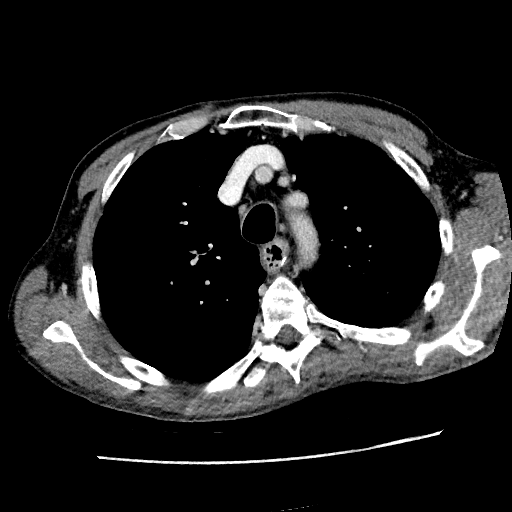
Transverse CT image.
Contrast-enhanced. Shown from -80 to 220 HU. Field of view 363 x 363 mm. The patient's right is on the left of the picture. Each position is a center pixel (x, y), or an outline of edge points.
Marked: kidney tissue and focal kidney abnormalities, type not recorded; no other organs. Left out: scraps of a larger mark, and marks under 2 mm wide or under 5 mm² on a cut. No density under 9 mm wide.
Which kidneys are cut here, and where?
This slice is roughly 16 cm above the level of the kidneys and shows no kidney.
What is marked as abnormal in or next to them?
None.